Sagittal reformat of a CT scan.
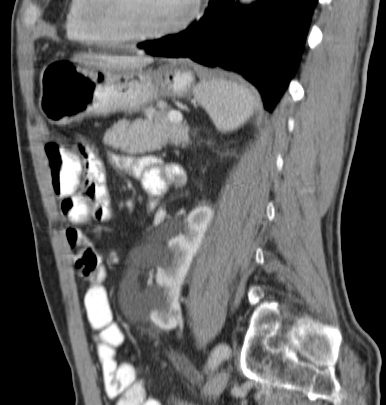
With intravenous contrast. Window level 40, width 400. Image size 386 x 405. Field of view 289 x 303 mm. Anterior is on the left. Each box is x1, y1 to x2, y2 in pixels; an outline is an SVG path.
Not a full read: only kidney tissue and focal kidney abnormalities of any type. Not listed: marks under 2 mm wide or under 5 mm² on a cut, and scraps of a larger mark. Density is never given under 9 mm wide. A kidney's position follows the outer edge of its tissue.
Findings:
Left kidney tissue: x1=149 y1=199 x2=215 y2=334.
No abnormality is recorded in the left kidney on this cut.